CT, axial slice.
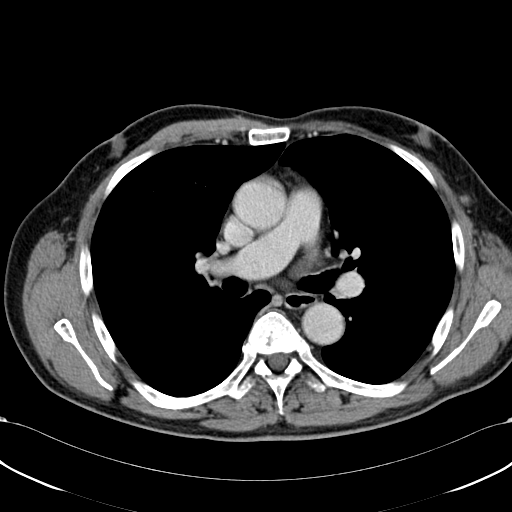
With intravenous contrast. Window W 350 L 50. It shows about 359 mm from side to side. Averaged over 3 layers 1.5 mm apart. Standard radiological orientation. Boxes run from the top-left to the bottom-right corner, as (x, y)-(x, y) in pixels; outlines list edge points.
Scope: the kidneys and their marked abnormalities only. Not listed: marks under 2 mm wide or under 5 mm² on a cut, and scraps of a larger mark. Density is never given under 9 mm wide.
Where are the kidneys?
This slice is about 17 cm above the level of the kidneys and shows no kidney.
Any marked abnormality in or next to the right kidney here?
No.
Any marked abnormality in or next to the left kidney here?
No.